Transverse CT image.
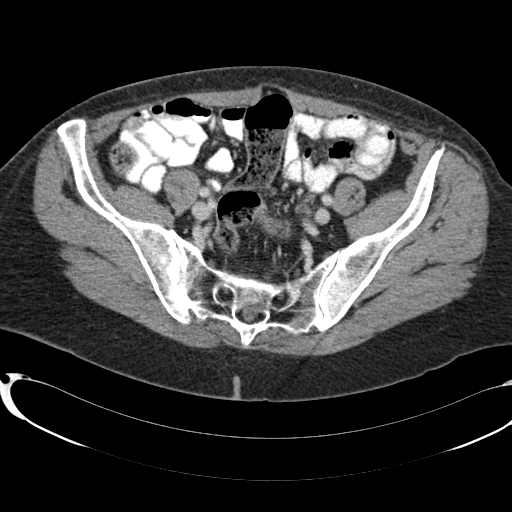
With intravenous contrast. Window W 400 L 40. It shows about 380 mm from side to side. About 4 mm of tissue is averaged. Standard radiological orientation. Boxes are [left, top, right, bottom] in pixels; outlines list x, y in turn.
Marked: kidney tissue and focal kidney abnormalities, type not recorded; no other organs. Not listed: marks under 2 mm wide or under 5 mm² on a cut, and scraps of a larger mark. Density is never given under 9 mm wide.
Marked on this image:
The slice lies below the level of the kidneys, by about 6 cm; no kidney tissue is cut.